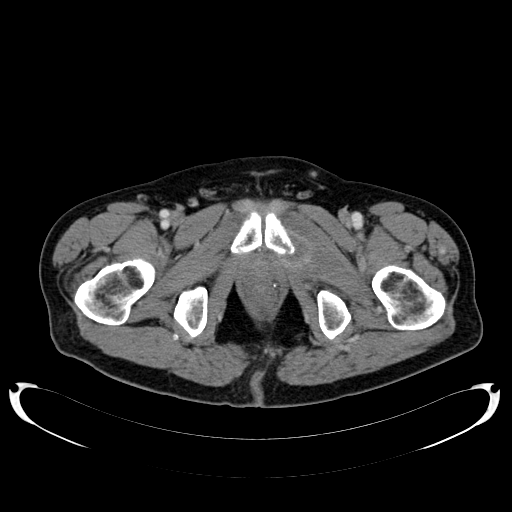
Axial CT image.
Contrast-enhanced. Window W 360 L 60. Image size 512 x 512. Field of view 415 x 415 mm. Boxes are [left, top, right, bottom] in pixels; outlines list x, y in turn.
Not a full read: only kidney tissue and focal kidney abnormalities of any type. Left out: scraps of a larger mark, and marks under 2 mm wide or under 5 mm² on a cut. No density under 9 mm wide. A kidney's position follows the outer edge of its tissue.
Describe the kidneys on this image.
The slice lies below the level of the kidneys, by roughly 21 cm; no kidney tissue is cut.